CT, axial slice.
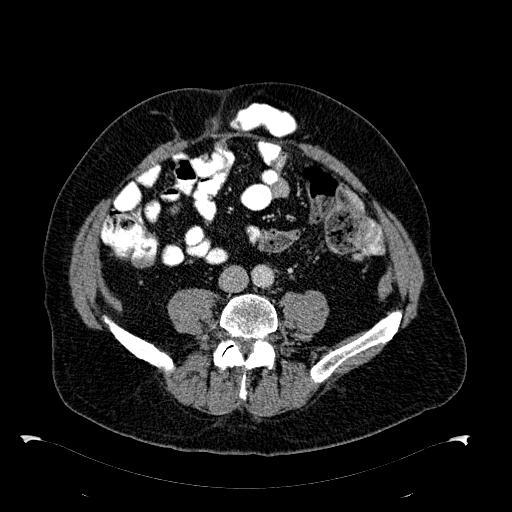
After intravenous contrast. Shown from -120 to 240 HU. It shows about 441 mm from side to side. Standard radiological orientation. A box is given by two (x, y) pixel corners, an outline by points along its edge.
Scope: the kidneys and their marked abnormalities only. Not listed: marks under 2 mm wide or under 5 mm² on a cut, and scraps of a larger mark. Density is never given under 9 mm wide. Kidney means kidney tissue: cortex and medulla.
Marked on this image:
No kidney is on this slice, which lies roughly 5 cm below the level of the kidneys.